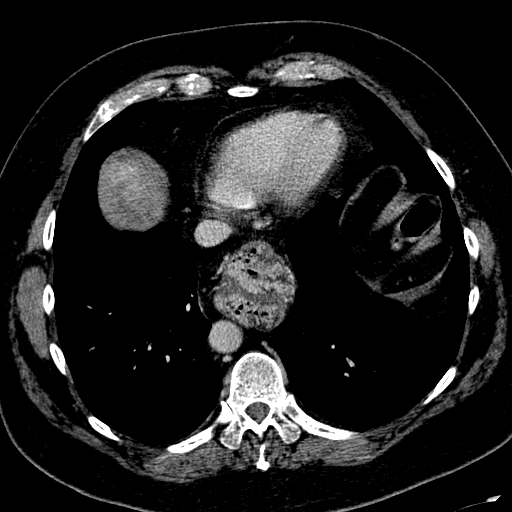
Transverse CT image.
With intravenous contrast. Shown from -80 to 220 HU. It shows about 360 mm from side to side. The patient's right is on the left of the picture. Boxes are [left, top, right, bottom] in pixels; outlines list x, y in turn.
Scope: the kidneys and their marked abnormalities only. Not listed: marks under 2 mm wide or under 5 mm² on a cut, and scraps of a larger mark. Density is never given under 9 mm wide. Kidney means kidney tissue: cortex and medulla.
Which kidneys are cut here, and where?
This slice is roughly 7 cm above the level of the kidneys and shows no kidney.
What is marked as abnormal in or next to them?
None.